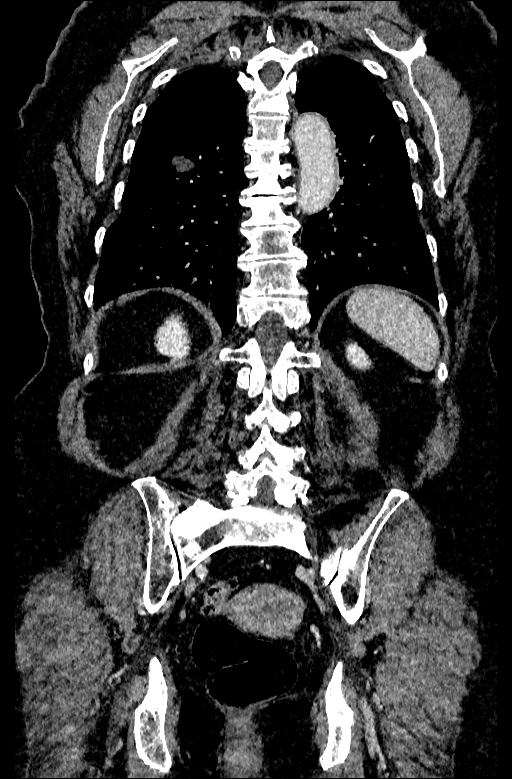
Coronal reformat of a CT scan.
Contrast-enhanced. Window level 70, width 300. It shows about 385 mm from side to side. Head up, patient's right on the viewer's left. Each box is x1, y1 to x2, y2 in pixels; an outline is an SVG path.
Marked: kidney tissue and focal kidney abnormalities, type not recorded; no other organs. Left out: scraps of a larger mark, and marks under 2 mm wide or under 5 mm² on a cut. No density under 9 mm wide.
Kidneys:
Right kidney tissue: x1=155 y1=315 x2=193 y2=369. Left kidney x1=343 y1=341 x2=373 y2=371.
No focal abnormality is marked in either kidney on this image.